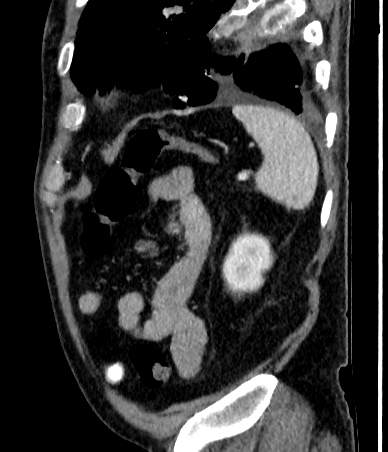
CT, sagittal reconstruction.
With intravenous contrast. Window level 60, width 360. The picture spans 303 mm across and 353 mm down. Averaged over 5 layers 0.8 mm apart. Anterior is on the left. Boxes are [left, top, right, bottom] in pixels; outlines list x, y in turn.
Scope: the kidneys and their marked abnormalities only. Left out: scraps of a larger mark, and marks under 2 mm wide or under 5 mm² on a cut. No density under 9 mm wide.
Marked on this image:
The left renal parenchyma is at [220, 232, 274, 294].
The left kidney shows no marked focal lesion here.